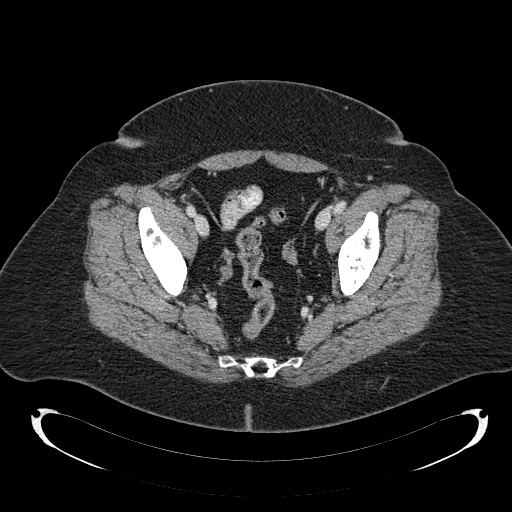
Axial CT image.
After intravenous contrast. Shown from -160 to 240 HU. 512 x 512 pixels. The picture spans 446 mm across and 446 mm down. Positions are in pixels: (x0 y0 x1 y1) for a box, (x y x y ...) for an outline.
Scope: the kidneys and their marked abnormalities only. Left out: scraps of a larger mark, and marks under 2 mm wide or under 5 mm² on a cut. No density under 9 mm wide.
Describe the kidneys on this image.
This slice is roughly 12 cm below the level of the kidneys and shows no kidney.